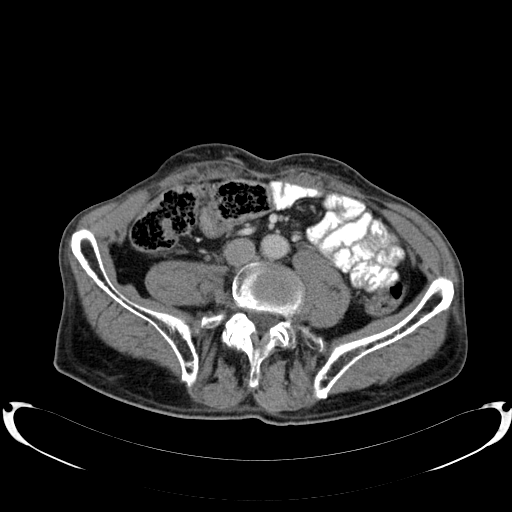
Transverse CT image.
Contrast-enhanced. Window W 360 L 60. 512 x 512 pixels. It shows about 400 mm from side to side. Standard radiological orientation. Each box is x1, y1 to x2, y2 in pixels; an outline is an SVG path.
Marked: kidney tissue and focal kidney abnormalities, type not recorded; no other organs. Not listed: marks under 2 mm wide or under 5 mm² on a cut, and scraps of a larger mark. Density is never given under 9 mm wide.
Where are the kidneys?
The slice lies below the level of the kidneys, by less than 3 cm; no kidney tissue is cut.
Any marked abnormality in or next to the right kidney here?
No.
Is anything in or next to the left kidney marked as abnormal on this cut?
No.